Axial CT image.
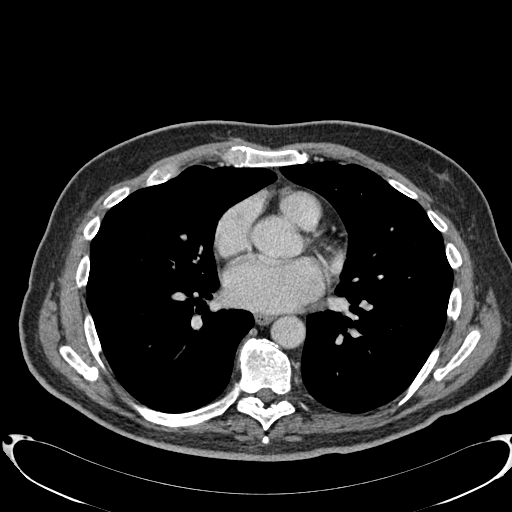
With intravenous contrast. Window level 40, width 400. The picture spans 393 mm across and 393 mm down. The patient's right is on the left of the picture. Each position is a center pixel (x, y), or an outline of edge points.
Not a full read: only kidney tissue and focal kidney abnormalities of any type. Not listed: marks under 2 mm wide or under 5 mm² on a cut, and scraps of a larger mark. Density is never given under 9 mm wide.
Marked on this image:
This slice is roughly 14 cm above the level of the kidneys and shows no kidney.